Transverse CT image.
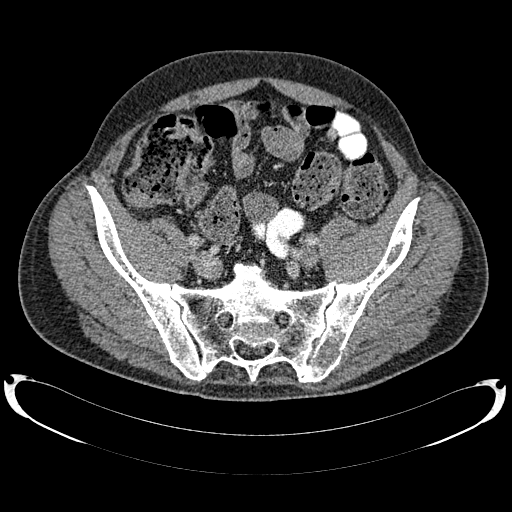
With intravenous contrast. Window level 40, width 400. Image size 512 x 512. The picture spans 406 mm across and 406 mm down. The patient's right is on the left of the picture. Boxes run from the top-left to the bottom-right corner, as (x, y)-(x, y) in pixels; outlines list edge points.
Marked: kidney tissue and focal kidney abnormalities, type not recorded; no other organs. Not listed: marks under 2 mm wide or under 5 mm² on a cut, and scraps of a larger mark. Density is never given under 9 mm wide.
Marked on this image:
No kidney is on this slice, which lies roughly 9 cm below the level of the kidneys.